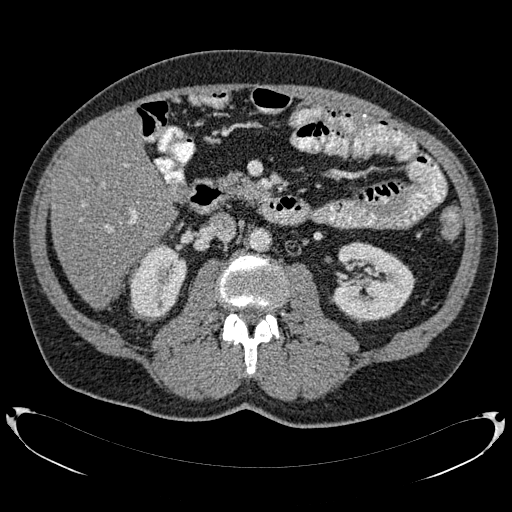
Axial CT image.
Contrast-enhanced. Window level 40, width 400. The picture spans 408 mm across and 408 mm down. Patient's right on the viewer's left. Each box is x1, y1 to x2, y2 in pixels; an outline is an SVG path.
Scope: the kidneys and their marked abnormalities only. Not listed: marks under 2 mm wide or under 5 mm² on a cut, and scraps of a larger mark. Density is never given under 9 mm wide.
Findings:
Right kidney tissue: x1=129 y1=244 x2=188 y2=319, cut through its upper pole. The left renal parenchyma is at x1=331 y1=241 x2=416 y2=322; the slice crosses its mid portion.
No focal lesion is recorded in either kidney on this cut.